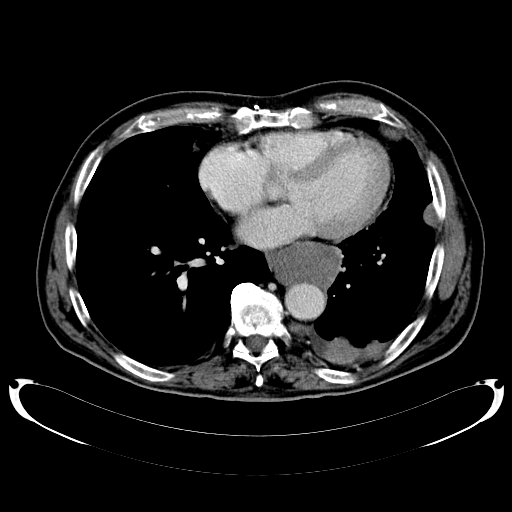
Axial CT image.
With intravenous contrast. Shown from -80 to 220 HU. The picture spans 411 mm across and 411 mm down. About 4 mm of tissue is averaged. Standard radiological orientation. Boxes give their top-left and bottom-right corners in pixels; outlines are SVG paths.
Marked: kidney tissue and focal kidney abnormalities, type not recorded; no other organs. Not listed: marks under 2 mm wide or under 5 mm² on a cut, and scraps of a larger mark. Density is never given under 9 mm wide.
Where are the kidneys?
No kidney is on this slice, which lies roughly 9 cm above the level of the kidneys.
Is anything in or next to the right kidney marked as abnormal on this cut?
No.
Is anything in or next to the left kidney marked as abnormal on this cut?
No.